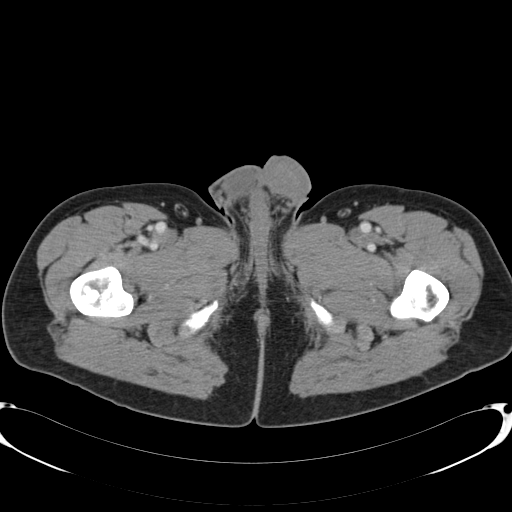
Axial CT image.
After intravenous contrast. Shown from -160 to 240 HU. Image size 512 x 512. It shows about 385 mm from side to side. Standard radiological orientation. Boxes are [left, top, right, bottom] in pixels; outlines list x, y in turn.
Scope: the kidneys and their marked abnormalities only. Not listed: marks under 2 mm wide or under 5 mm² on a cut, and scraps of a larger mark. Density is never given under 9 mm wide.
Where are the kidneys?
This slice is roughly 23 cm below the level of the kidneys and shows no kidney.
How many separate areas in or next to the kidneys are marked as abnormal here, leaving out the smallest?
None.